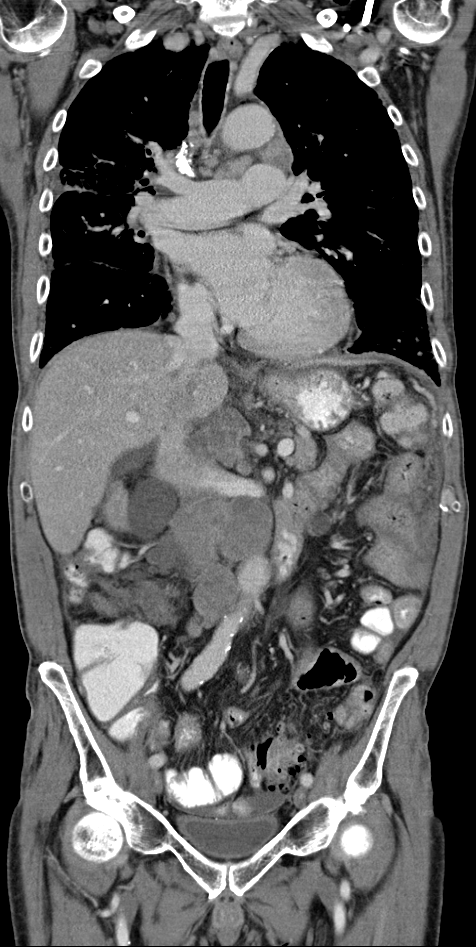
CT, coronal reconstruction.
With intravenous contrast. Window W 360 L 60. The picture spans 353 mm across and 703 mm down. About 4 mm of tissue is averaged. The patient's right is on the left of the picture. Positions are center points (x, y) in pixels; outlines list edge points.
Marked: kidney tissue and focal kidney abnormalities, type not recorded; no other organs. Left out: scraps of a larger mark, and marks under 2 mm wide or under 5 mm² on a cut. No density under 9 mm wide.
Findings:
Right kidney tissue: outline (118, 485) (126, 487) (129, 491) (128, 527) (125, 531) (116, 531) (111, 528) (106, 522) (103, 514) (103, 505) (111, 488). No left kidney on this image.
No focal abnormality is marked in the right kidney on this image.